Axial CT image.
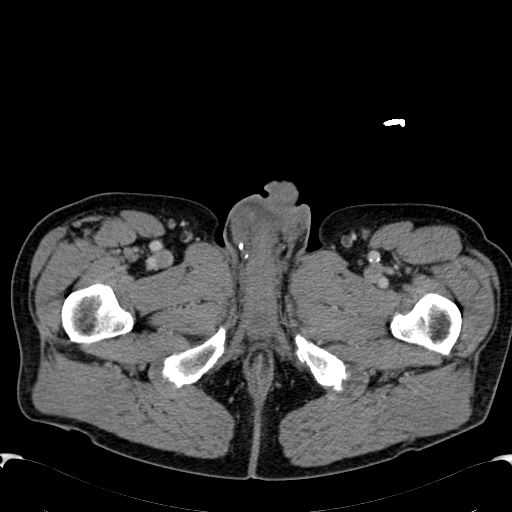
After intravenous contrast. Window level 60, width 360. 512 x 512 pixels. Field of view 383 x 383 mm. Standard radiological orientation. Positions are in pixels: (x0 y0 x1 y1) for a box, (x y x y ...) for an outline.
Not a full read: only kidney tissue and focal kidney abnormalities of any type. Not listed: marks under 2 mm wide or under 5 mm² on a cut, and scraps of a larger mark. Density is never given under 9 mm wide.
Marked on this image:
No kidney is on this slice, which lies roughly 24 cm below the level of the kidneys.